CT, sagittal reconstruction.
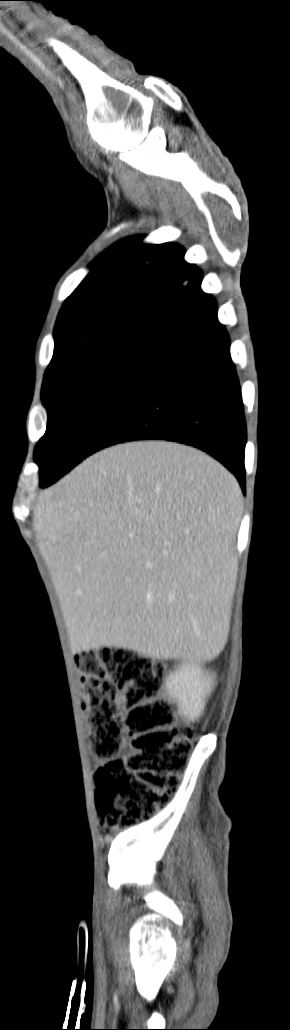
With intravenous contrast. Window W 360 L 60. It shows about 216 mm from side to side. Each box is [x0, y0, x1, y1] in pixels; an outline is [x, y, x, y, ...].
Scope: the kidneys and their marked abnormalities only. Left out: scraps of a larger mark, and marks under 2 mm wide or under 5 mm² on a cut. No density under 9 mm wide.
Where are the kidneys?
Right kidney tissue: outline [190, 660, 194, 660, 199, 665, 203, 666, 204, 673, 206, 675, 211, 676, 212, 687, 209, 689, 209, 693, 204, 701, 204, 708, 202, 713, 192, 721, 186, 721, 184, 719, 185, 715, 182, 713, 180, 705, 177, 703, 177, 701, 172, 697, 172, 695, 167, 691, 165, 686, 170, 676, 178, 665, 180, 663].
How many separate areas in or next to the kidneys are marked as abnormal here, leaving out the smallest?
None.
The right kidney shows no marked lesion here.